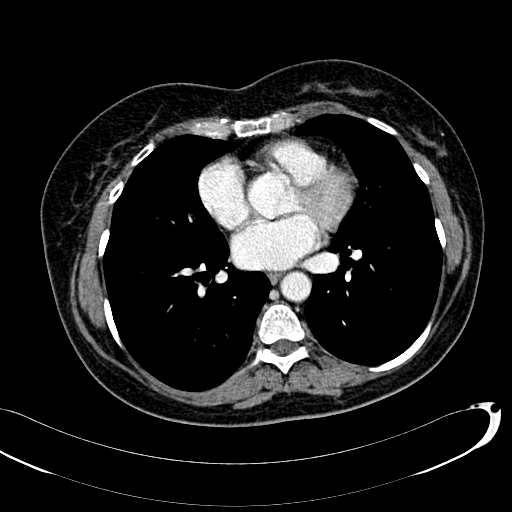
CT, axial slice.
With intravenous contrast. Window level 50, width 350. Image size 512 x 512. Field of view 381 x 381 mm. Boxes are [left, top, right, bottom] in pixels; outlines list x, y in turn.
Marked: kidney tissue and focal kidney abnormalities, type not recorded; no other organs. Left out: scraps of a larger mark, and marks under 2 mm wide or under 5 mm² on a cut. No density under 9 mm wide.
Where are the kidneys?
This slice is roughly 12 cm above the level of the kidneys and shows no kidney.
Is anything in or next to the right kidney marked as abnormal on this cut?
No.
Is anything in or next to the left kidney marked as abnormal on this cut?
No.